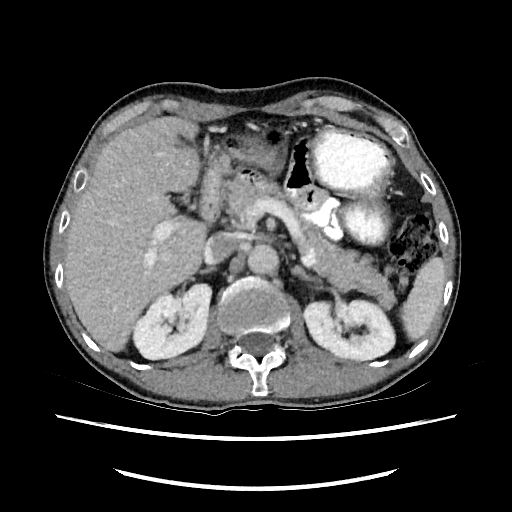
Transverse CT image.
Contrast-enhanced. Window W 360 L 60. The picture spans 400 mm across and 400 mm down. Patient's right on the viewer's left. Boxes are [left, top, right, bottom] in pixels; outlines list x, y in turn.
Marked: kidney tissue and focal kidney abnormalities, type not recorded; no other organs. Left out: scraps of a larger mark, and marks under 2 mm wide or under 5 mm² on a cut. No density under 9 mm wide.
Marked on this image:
The right renal parenchyma is at [133, 282, 214, 363]. The left renal parenchyma is at [302, 298, 396, 362]; the slice crosses its interpolar region.
No focal abnormality is recorded in either kidney on this cut.